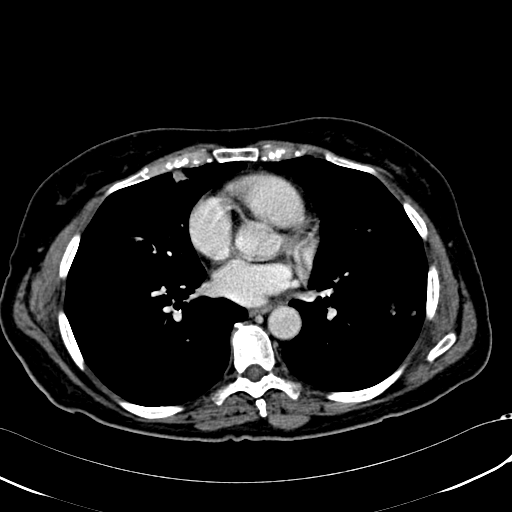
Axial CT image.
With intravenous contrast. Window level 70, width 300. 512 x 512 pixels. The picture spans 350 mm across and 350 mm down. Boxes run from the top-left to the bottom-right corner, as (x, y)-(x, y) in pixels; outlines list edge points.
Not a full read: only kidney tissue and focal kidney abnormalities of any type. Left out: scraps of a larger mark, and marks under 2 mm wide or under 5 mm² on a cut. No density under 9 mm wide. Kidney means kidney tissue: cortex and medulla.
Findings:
This slice is roughly 12 cm above the level of the kidneys and shows no kidney.